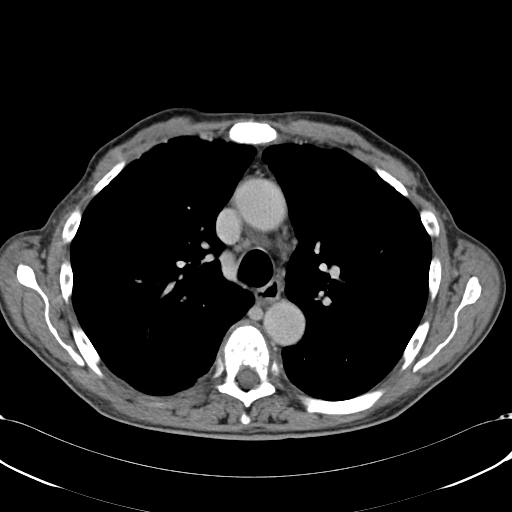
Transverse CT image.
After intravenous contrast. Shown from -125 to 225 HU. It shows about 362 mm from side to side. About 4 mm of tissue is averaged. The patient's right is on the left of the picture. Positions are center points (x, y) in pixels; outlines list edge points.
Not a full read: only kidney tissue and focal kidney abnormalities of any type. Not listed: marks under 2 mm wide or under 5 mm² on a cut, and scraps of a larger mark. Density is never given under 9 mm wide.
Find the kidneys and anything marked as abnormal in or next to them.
This slice is about 18 cm above the level of the kidneys and shows no kidney.